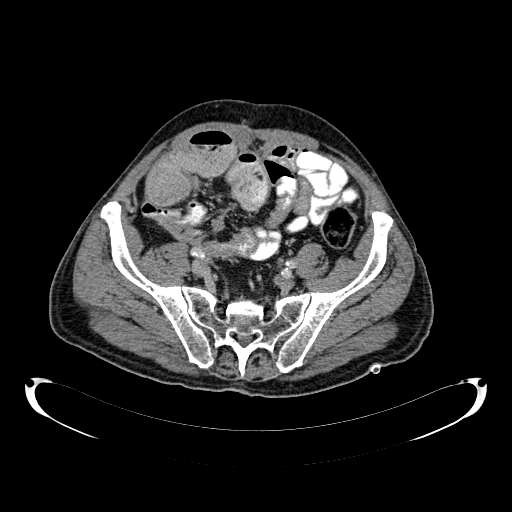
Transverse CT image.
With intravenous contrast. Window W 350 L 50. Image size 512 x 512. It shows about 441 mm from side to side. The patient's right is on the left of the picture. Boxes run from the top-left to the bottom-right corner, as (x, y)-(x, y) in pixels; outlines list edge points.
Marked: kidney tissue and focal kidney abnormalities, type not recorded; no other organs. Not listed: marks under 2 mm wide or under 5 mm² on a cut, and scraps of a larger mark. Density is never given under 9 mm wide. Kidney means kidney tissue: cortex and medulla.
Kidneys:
The slice lies below the level of the kidneys, by about 4 cm; no kidney tissue is cut.